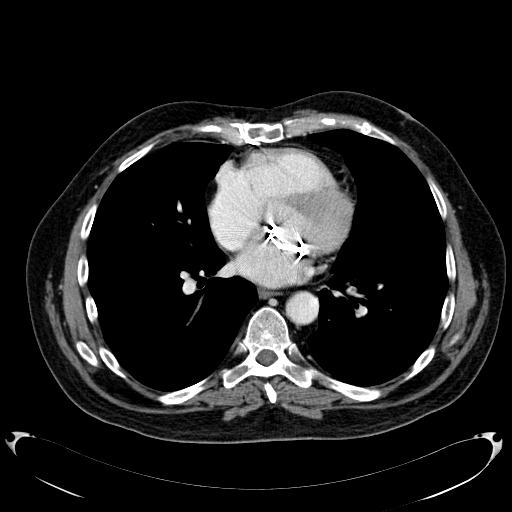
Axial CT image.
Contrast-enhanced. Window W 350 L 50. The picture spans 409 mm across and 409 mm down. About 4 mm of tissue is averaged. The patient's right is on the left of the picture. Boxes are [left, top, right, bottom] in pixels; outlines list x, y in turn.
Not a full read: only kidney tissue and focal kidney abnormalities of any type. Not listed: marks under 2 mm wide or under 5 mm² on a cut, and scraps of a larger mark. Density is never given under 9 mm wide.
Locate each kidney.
The slice lies above the level of the kidneys, by about 8 cm; no kidney tissue is cut.
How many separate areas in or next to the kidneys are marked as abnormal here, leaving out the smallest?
None.